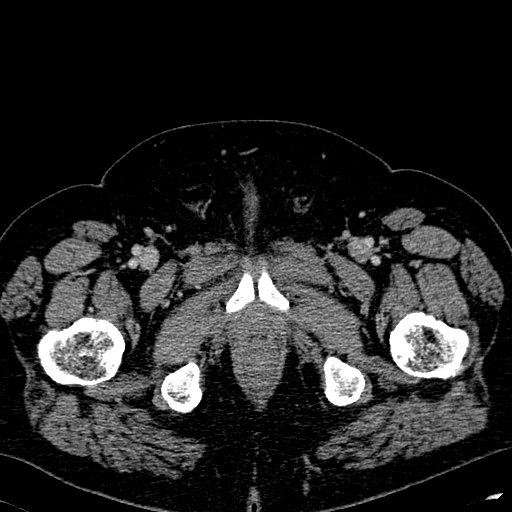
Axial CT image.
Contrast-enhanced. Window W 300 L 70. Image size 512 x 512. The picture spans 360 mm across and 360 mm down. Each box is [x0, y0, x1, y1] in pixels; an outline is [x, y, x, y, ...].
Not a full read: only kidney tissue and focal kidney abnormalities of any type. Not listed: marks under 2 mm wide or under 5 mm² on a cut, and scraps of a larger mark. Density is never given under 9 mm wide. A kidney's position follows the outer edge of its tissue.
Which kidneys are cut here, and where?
This slice is about 24 cm below the level of the kidneys and shows no kidney.
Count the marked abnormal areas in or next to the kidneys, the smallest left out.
None.